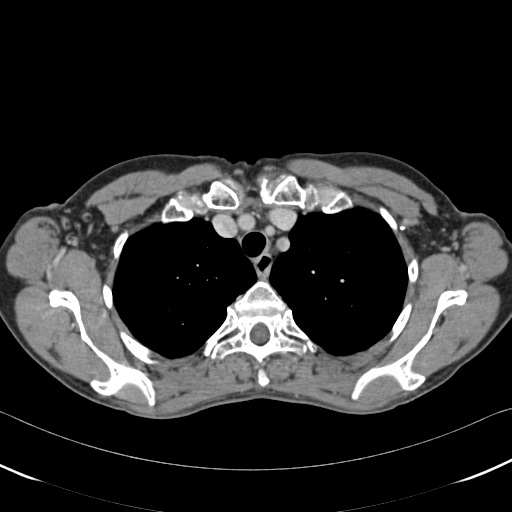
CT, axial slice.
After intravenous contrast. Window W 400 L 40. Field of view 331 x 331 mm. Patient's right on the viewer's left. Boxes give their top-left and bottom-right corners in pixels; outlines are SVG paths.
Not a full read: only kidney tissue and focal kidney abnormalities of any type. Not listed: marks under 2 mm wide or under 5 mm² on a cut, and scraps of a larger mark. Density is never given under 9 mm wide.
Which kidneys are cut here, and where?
The slice lies above the level of the kidneys, by roughly 21 cm; no kidney tissue is cut.
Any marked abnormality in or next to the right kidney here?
No.
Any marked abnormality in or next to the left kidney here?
No.